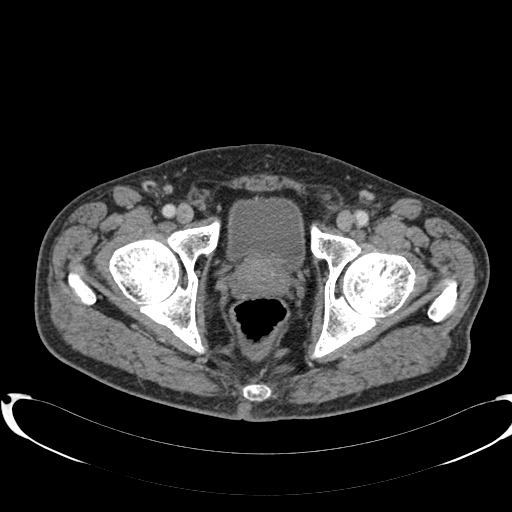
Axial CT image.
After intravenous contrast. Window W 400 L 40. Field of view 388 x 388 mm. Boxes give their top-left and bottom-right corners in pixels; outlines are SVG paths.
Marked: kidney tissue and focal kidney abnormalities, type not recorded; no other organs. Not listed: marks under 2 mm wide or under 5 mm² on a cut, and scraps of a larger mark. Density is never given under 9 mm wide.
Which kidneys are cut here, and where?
This slice is about 16 cm below the level of the kidneys and shows no kidney.
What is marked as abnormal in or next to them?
None.